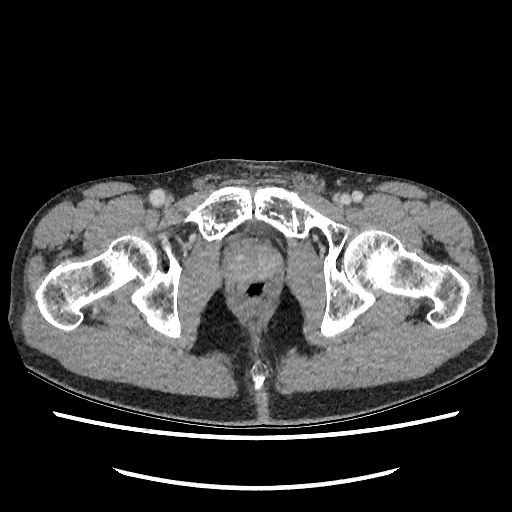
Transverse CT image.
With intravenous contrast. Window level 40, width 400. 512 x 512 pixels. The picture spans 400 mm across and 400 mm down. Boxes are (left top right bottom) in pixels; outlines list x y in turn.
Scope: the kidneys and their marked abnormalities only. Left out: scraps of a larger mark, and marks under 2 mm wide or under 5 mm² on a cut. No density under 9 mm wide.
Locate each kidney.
This slice is roughly 21 cm below the level of the kidneys and shows no kidney.
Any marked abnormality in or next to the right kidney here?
No.
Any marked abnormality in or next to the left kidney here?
No.